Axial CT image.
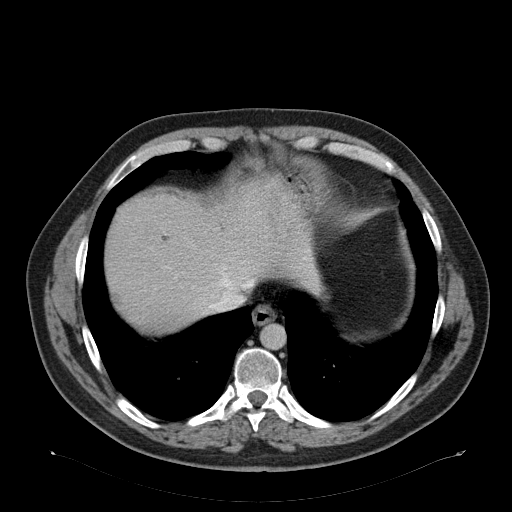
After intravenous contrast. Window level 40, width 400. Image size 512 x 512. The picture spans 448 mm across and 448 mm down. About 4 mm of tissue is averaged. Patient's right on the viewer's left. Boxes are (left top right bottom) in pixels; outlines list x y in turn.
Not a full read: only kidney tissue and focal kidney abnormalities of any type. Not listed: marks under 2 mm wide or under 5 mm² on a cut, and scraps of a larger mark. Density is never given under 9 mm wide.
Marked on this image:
This slice is about 6 cm above the level of the kidneys and shows no kidney.